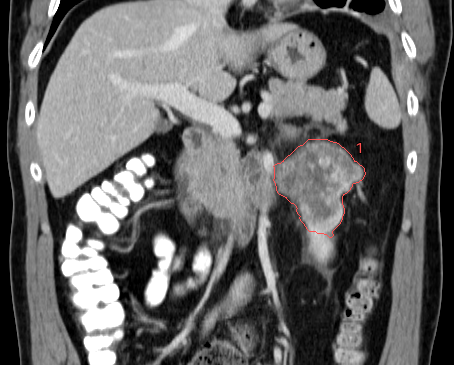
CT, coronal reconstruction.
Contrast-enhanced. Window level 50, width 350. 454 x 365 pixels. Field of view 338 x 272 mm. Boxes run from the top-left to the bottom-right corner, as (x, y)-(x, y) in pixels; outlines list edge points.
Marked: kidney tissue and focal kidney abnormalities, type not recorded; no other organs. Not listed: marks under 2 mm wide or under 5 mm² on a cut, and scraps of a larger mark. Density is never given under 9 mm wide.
No right kidney on this image. Left kidney (305, 228)-(334, 264).
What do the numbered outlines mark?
1. The left kidney has a lesion of 72 mm, about 65 HU inside, darker than the nearby kidney tissue (about 130 HU).